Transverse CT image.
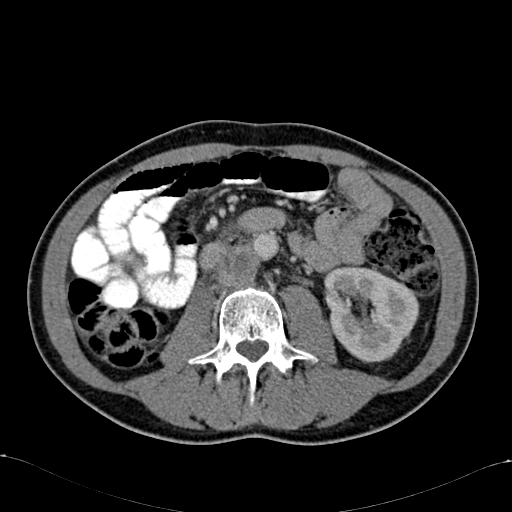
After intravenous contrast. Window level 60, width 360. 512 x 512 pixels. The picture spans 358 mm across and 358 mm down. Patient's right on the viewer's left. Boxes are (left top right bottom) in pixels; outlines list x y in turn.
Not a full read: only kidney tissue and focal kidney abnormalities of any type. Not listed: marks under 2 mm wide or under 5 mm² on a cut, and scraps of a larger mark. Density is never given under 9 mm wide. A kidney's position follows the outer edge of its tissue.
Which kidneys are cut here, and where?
The right kidney is absent. Left kidney (323 265 421 364).
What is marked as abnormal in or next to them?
No focal abnormality is marked in the left kidney on this image.